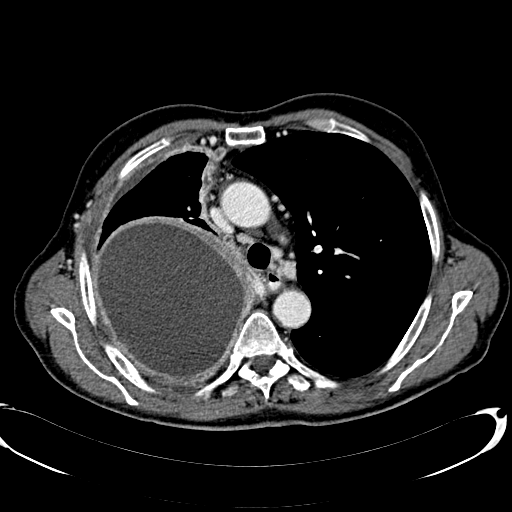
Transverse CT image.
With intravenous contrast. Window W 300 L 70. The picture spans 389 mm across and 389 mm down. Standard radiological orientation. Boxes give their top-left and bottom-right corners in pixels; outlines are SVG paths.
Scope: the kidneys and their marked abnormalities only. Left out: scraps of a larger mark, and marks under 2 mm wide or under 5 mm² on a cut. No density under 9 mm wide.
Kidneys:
The slice lies above the level of the kidney, by roughly 18 cm; no kidney tissue is cut.